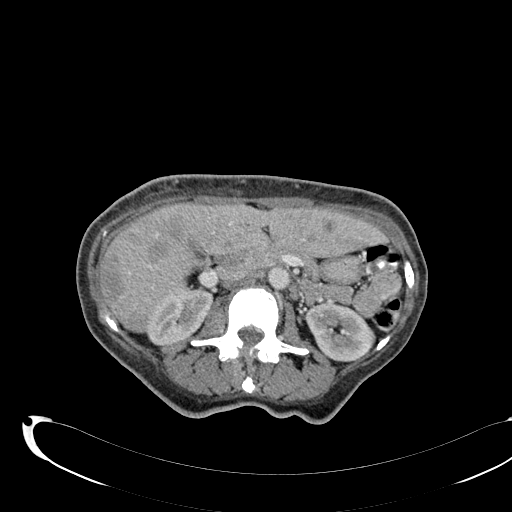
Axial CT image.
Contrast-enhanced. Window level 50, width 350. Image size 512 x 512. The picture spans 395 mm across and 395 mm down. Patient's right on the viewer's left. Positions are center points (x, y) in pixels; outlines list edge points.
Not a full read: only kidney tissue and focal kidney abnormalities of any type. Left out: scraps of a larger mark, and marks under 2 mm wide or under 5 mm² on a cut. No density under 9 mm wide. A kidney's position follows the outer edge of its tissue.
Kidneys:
Right kidney tissue: outline (181, 287) (188, 291) (203, 291) (212, 295) (212, 302) (205, 316) (204, 321) (199, 328) (182, 341) (170, 344) (155, 344) (151, 341) (149, 334) (152, 317) (158, 306) (166, 298). Left kidney tissue: outline (325, 303) (332, 303) (350, 309) (364, 321) (372, 333) (373, 343) (369, 350) (360, 359) (354, 361) (339, 361) (333, 359) (322, 350) (314, 340) (307, 323) (307, 314) (310, 309), at the level of its lower pole.
No focal abnormality is recorded in either kidney on this cut.